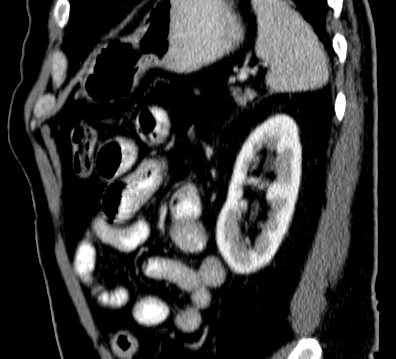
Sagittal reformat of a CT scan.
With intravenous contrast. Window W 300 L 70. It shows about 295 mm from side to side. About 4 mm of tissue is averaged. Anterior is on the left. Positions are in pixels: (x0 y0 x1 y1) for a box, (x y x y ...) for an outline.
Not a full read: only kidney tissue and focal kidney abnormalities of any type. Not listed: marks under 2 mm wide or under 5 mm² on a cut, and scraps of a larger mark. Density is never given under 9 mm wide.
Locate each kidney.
Left kidney tissue: (214 113 304 277).
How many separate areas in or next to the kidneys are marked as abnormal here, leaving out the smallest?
One.
- Focal lesion of the left kidney, posterior upper pole, 6 x 4 mm, at (283 147 293 154).